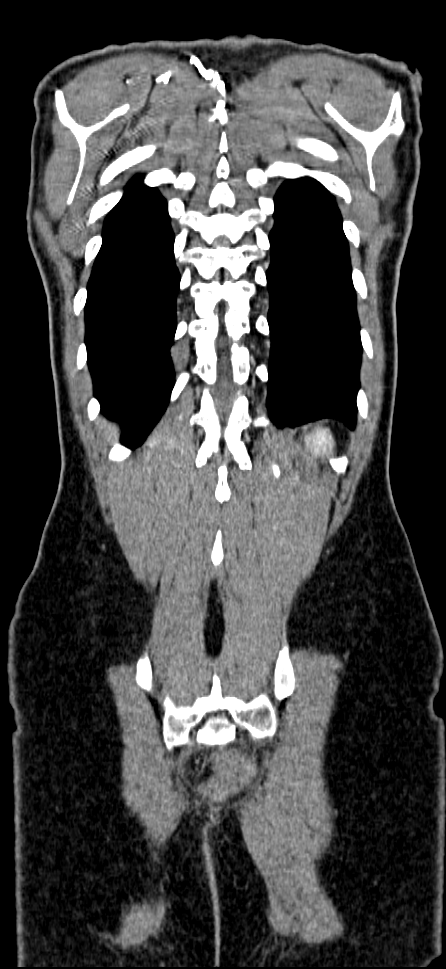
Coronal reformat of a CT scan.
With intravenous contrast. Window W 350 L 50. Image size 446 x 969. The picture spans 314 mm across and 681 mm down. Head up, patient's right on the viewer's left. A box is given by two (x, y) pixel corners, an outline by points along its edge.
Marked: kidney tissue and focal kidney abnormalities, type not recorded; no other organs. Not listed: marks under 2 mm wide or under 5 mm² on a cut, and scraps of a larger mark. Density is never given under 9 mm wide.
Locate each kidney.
The right kidney is not seen on this cut. The left renal parenchyma is at (304, 427)-(337, 459).
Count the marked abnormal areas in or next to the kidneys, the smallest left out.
None.
No focal abnormality is marked in the left kidney on this image.